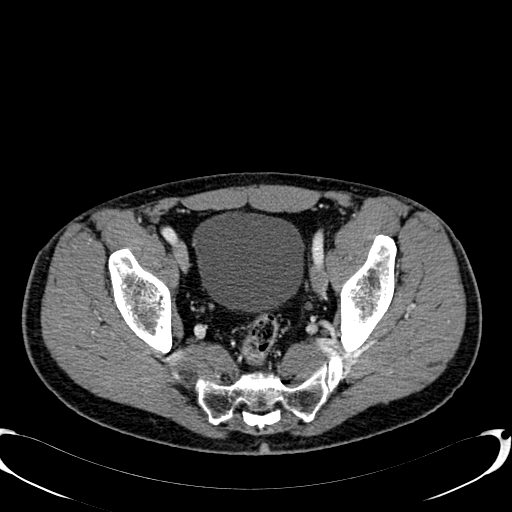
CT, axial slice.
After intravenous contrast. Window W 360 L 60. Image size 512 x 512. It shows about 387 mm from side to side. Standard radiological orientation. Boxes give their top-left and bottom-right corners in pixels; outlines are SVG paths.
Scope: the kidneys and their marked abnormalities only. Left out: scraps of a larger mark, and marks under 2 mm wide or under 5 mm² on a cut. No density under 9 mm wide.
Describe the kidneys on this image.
This slice is roughly 18 cm below the level of the kidney and shows no kidney.